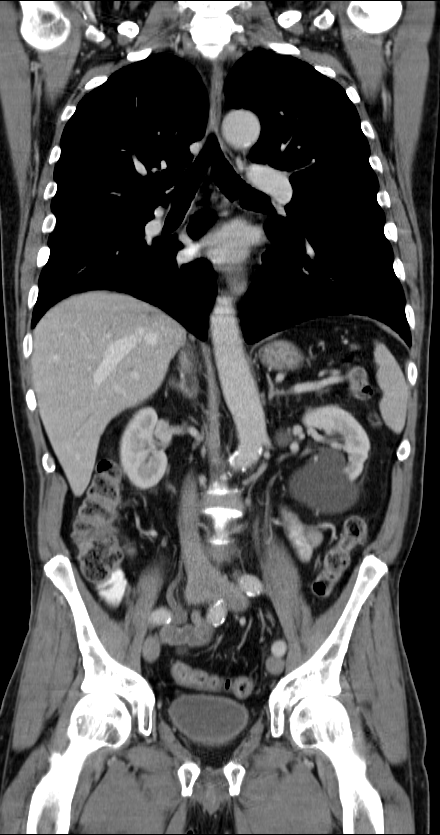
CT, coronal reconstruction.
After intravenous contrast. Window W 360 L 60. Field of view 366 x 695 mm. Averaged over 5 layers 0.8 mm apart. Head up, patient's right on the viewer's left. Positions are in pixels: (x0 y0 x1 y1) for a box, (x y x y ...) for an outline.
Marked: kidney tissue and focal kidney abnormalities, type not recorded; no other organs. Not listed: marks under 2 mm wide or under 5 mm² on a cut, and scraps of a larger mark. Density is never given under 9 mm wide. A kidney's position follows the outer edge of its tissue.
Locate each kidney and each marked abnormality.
The right renal parenchyma is at (118 404 169 491). Left kidney tissue: outline (324 405 339 407 353 415 362 427 369 440 370 450 365 465 355 480 351 479 345 471 344 455 347 452 343 449 343 440 341 437 333 433 323 432 316 427 304 422 305 416 311 410).
The left kidney has an abnormality of 19 mm, medial part, outline (279 429 292 429 294 431 294 438 292 442 285 448 279 448 274 443 273 440 274 433); on this cut it lies apart from the kidney tissue, which it reaches on other slices; about 10 HU inside.
60 mm abnormality of the left kidney, outline (323 447 338 449 344 455 345 470 353 480 359 484 360 487 358 501 342 514 324 515 316 513 297 502 289 492 289 480 293 473 309 462 316 460 318 458 317 455 319 451); average density 5 HU, near water density.